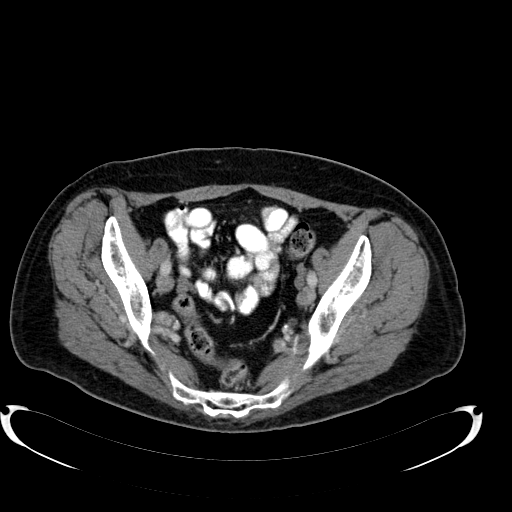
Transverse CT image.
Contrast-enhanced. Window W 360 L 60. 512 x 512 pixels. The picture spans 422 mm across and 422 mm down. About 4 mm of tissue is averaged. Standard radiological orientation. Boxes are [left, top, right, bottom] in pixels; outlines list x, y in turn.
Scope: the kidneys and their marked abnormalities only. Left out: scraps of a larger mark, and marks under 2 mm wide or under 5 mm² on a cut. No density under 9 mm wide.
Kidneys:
The slice lies below the level of the kidneys, by about 12 cm; no kidney tissue is cut.